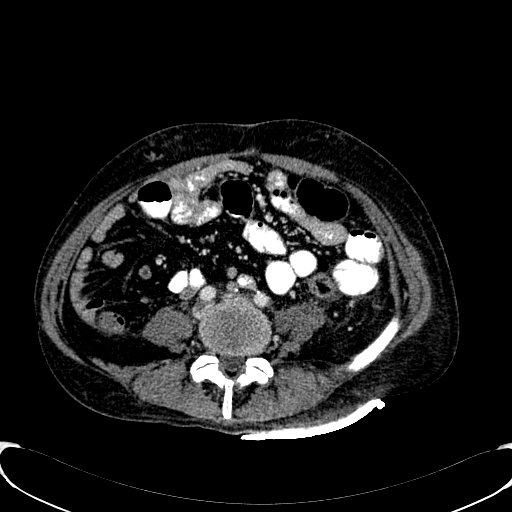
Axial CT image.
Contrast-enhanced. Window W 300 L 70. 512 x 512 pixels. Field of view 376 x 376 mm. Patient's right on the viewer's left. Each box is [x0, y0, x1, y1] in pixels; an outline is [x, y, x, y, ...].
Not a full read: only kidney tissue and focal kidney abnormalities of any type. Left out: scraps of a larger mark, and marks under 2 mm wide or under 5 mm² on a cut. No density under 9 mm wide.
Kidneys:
No kidney is on this slice, which lies roughly 3 cm below the level of the kidneys.